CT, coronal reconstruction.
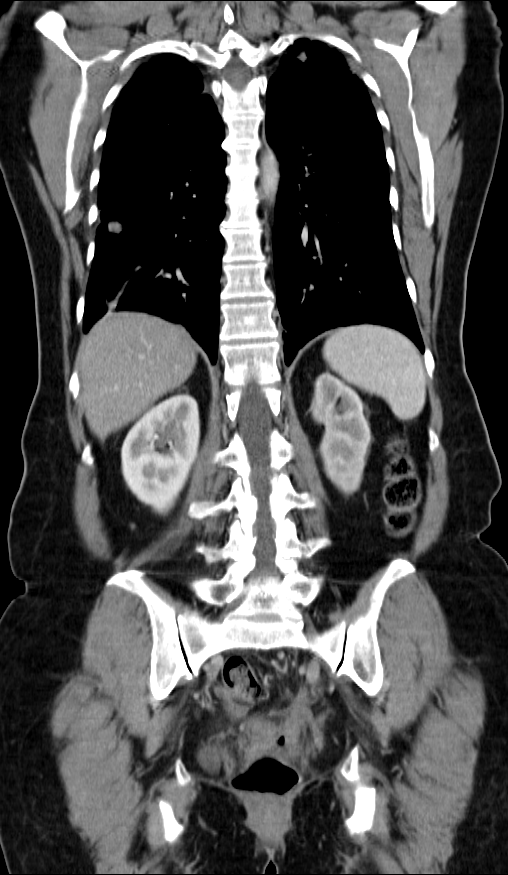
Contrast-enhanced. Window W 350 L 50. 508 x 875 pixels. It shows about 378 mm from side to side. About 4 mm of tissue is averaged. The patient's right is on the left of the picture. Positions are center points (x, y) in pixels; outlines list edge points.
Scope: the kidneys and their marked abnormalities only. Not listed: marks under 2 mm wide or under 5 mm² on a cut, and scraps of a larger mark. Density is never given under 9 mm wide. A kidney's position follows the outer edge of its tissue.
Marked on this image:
Right kidney tissue: outline (178, 393) (189, 393) (197, 402) (199, 410) (198, 451) (195, 461) (173, 506) (167, 512) (159, 512) (151, 506) (141, 502) (126, 483) (124, 475) (122, 473) (121, 449) (129, 431) (141, 417) (156, 405). Left kidney tissue: outline (322, 373) (331, 373) (355, 391) (363, 403) (363, 411) (370, 424) (371, 442) (368, 447) (362, 480) (358, 489) (352, 494) (344, 494) (331, 480) (324, 469) (324, 463) (320, 453) (320, 446) (324, 436) (324, 426) (314, 419) (312, 414) (312, 405) (315, 382).
No focal abnormality is marked in either kidney on this image.